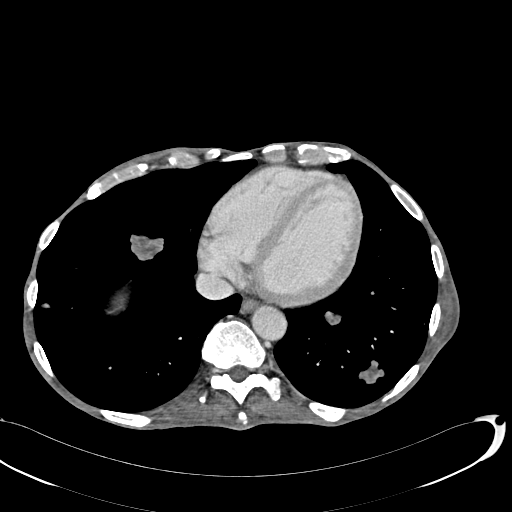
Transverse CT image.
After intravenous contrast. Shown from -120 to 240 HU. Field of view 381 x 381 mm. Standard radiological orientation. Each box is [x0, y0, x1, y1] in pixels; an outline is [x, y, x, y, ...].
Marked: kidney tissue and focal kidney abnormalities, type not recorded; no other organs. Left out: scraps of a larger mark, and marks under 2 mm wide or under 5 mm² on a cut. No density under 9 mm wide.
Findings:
No kidney is on this slice, which lies about 11 cm above the level of the kidney.